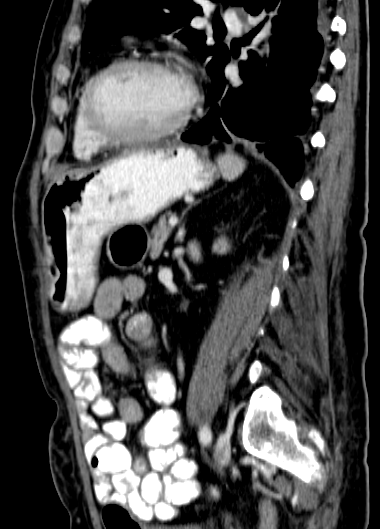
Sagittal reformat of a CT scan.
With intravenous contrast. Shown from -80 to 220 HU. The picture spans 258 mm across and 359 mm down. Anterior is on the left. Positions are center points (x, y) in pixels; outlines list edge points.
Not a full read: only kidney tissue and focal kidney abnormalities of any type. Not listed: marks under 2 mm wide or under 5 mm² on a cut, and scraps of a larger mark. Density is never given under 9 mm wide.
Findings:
The left renal parenchyma is at center (195, 251).
Left renal lesion, at center (221, 245); seen only at its margin on this cut.